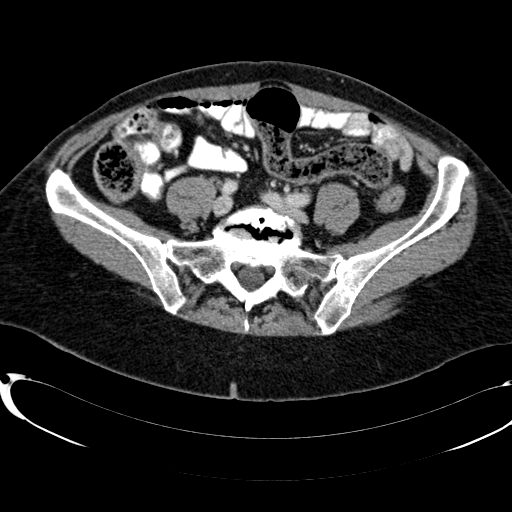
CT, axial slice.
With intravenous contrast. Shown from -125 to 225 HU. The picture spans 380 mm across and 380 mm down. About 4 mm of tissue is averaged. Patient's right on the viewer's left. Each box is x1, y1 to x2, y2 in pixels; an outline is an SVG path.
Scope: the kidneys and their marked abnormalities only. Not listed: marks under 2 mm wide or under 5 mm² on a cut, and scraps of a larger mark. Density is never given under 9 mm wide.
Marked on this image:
No kidney is on this slice, which lies less than 3 cm below the level of the kidneys.